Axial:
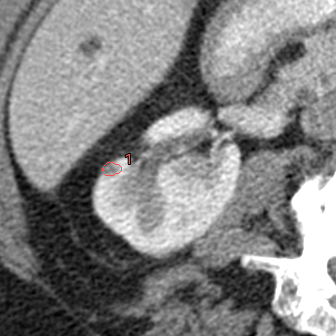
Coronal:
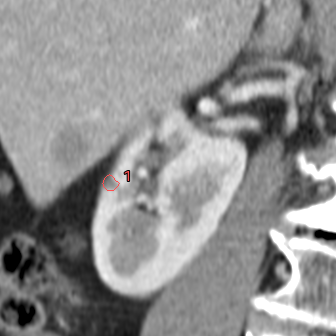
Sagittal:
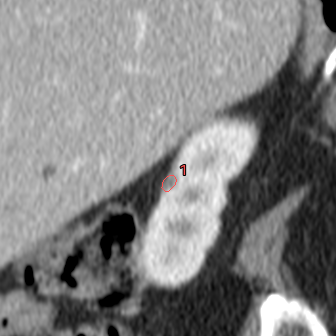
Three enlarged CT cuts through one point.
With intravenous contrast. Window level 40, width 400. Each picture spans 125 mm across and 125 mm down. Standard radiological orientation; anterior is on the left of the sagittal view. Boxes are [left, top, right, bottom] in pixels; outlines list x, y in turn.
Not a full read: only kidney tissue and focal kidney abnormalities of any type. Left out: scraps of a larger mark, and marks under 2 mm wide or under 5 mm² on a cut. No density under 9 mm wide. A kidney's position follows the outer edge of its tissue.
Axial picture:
Right kidney tissue: [92, 144, 241, 257], at the level of its middle third.
1. The right kidney has an abnormality of 6 x 4 mm, anterolateral part.
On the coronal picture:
The right renal parenchyma is at [90, 99, 249, 301].
1. The right kidney has an abnormality of 5 x 5 mm, lateral part.
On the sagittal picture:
The right renal parenchyma is at [136, 118, 257, 288].
1. The right kidney has an abnormality of 6 x 4 mm, anterior part.
The abnormality at [102, 161, 122, 176] (axial), [102, 174, 120, 191] (coronal) and [161, 175, 177, 192] (sagittal) is one and the same: right kidney, anterolateral part, at the junction of the lower third and middle third, 6 mm wide, 4 mm deep and 5 mm tall on these cuts.